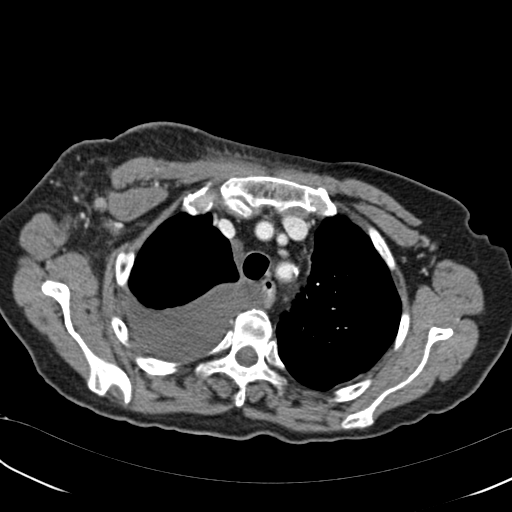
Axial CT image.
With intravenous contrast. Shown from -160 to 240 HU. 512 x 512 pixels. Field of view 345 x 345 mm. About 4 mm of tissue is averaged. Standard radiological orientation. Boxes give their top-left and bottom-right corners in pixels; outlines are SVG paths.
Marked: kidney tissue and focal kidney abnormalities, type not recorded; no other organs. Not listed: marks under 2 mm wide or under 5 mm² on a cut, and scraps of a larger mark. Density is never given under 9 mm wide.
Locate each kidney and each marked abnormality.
The slice lies above the level of the kidney, by about 20 cm; no kidney tissue is cut.